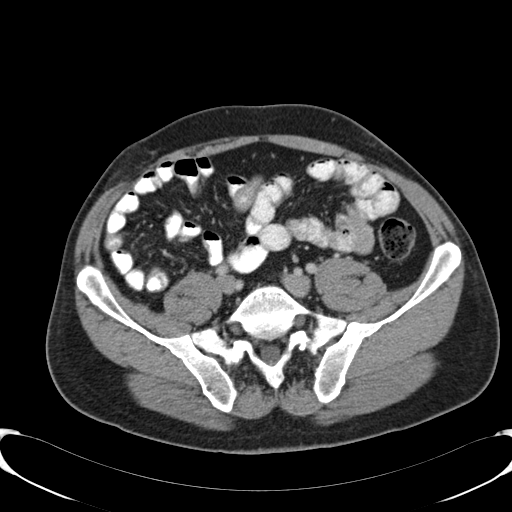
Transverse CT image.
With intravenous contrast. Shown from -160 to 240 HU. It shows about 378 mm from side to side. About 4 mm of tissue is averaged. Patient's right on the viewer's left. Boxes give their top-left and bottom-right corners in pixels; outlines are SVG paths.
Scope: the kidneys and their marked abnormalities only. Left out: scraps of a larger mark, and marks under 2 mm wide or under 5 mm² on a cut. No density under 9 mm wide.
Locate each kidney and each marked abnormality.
This slice is roughly 4 cm below the level of the kidney and shows no kidney.